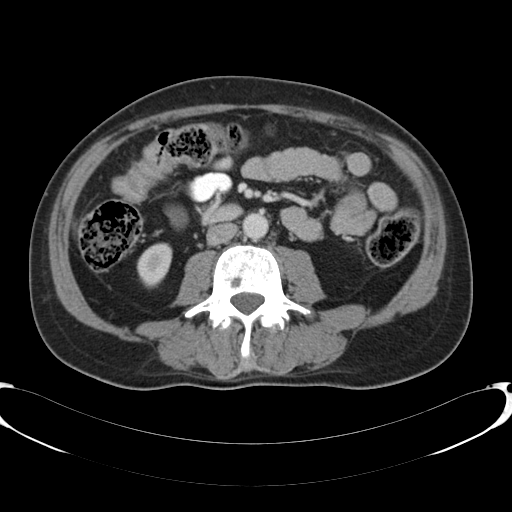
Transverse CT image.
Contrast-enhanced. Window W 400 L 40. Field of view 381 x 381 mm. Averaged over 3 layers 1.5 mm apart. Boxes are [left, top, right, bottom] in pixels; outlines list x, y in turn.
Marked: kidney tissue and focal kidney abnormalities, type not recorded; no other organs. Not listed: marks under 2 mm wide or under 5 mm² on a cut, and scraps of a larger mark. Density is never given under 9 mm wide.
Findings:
Right kidney tissue: outline [157, 243, 167, 243, 171, 247, 172, 261, 163, 281, 159, 285, 153, 286, 151, 288, 150, 286, 146, 286, 142, 282, 140, 275, 138, 274, 137, 265, 138, 259, 144, 253, 144, 251, 147, 250, 149, 247, 156, 245]; the slice crosses its lower third. The left kidney is not seen on this cut.
No focal lesion is recorded in the right kidney on this cut.